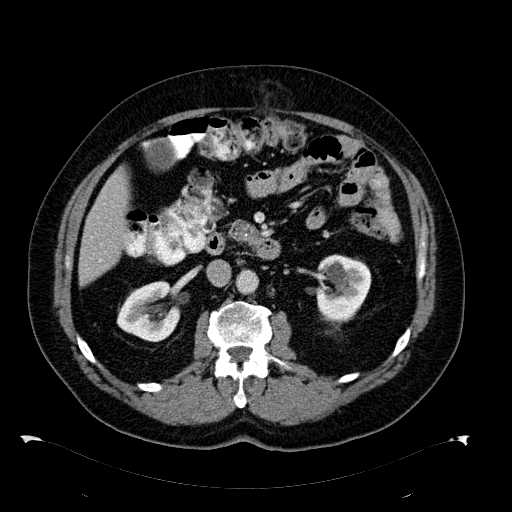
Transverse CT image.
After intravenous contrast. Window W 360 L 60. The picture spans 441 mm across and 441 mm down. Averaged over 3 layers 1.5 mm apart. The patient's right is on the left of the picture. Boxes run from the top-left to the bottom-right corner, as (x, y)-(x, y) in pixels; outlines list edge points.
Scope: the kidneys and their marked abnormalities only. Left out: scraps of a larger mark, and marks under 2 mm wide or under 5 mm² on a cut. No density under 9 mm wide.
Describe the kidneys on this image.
The right renal parenchyma is at (115, 280)-(182, 343). Left kidney tissue: outline (330, 255) (342, 255) (343, 257) (360, 261) (367, 266) (371, 275) (371, 284) (368, 293) (360, 308) (355, 312) (351, 318) (341, 320) (340, 322) (337, 320) (331, 320) (326, 318) (323, 315) (323, 313) (319, 310) (317, 302) (317, 289) (324, 285) (326, 287) (326, 292) (328, 294) (337, 293) (337, 285) (332, 282) (329, 277) (337, 279) (342, 275) (344, 271) (342, 265) (338, 262) (330, 267) (328, 274) (319, 271) (318, 267) (320, 262) (325, 258) (329, 257).
1.5 x 1.3 cm abnormality of the left kidney, anterior part, at (327, 261)-(345, 280); mean about 10 HU, close to water in density.
No abnormality is recorded in the right kidney on this cut.